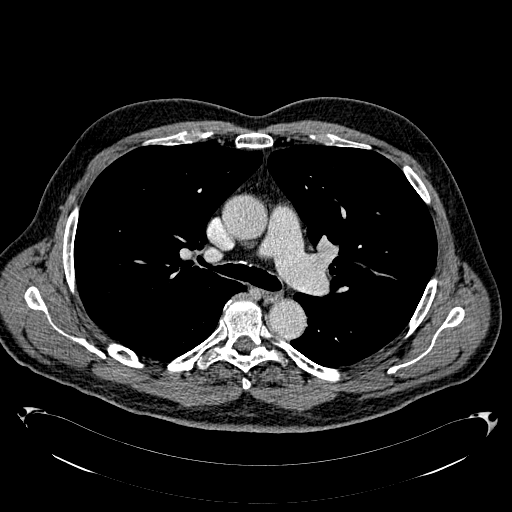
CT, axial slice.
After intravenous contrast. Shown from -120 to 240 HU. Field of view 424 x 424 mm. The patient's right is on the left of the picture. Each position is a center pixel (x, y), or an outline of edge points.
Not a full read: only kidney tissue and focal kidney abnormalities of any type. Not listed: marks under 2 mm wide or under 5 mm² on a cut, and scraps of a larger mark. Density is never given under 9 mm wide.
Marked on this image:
No kidney is on this slice, which lies roughly 17 cm above the level of the kidney.